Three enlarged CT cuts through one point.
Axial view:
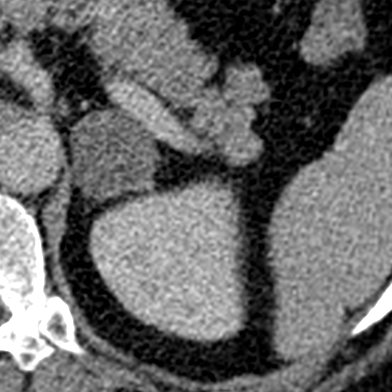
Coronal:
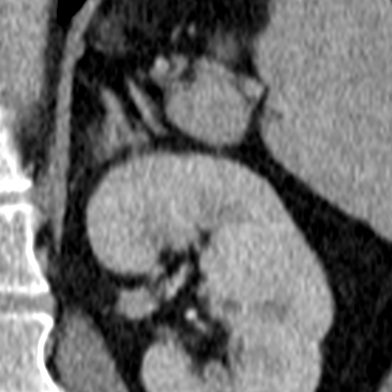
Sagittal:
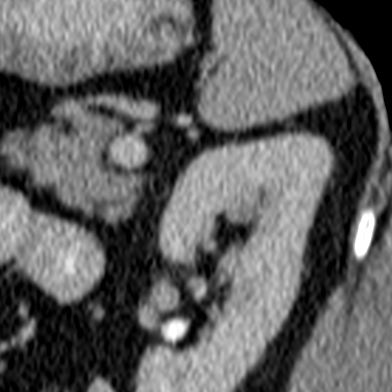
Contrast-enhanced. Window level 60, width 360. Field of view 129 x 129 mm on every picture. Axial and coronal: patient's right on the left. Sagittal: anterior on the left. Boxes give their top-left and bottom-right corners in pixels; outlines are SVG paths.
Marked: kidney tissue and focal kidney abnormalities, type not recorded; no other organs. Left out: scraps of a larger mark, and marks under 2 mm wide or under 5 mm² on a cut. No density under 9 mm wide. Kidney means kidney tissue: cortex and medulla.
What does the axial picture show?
Left kidney tissue: outline M198 184H216L222 187L231 199V210L234 214V244L237 249L239 316L236 325L226 332L230 336L225 339H192L187 336H181L173 331H167L158 325L147 322L136 314H133L107 285L96 263L95 253L93 251V235L95 229L98 222L105 215L121 207L128 206L139 195L144 193L179 190L184 187H195Z; the slice crosses its upper pole.
No focal abnormality is marked in the left kidney on this image.
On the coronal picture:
Left kidney tissue: outline M172 155H219L262 179L268 184L305 242L329 287L330 302V326L324 331L319 343L321 375L316 382L314 391H148L143 362L150 347L158 345H177L190 350L196 359L201 355H206L212 359L224 361L231 352L232 348L230 344L237 339L233 325L224 309L217 299L201 285L204 275L199 267V261L203 256L198 247L182 246L170 250L162 257L158 270L155 273H118L109 268L101 260L90 236L87 226L90 208L102 184L110 176L123 169L134 160L142 159L147 156L161 158Z (cut off by the picture's edge).
The left kidney shows no marked focal abnormality here.
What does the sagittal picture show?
Left kidney tissue: outline M285 132H312L316 134L331 150L332 160L308 231L303 251L298 290L282 322L270 341L231 391H139V376L147 362L146 356L148 354L151 352H160L165 355H182L188 349L202 345L208 338L220 311L226 304L227 258L245 239L240 227L232 220L223 219L218 223L207 245L194 259H179L169 254L164 249L161 244L162 220L167 206L173 198L179 184L187 174L191 161L203 155H209L215 151L230 150L241 145L262 141Z (cut off by the picture's edge).
No focal abnormality is recorded in the left kidney on this cut.